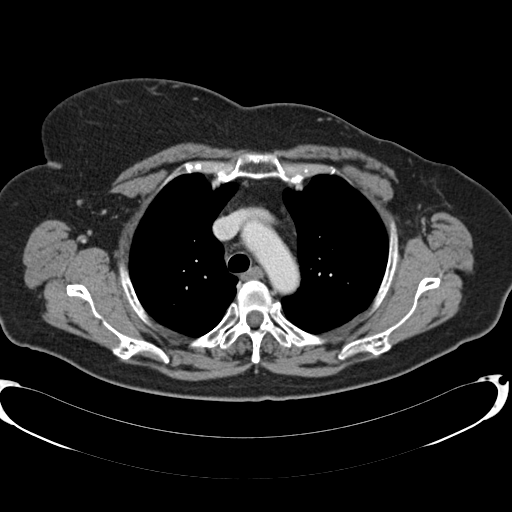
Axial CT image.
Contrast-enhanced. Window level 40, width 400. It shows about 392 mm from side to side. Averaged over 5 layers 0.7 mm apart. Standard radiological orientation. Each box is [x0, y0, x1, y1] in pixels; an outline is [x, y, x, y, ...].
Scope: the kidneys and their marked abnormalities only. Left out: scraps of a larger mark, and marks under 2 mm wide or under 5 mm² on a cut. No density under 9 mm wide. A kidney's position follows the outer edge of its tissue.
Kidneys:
No kidney is on this slice, which lies roughly 18 cm above the level of the kidneys.